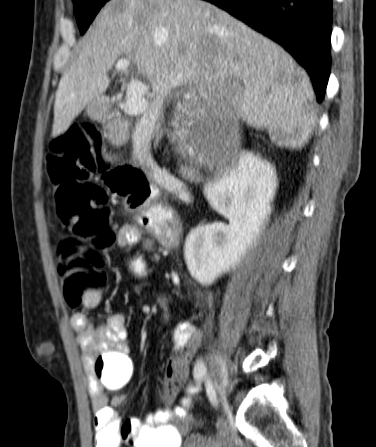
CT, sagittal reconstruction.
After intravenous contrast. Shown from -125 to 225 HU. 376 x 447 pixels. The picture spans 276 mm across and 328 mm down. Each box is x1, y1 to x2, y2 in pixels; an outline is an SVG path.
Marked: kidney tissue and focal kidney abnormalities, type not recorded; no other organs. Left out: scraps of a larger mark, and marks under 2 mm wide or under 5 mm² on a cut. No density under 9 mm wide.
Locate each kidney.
Right kidney tissue: outline M252 153L255 155H259L270 164L275 174V178L277 180L275 194L268 208V212L264 220L263 226L251 239L247 249L242 253L243 257L239 263L231 266V269L229 271L224 272L221 277H219L212 283L201 284L191 276V273L187 267L188 263L184 255L188 235L195 228L198 227H203L216 222L225 223L227 225L230 222L224 215L217 212L213 207L207 197L205 188L223 177L224 174L229 169L232 168L239 157L243 154L248 155Z.
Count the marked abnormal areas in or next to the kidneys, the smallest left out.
None.
No abnormality is recorded in the right kidney on this cut.